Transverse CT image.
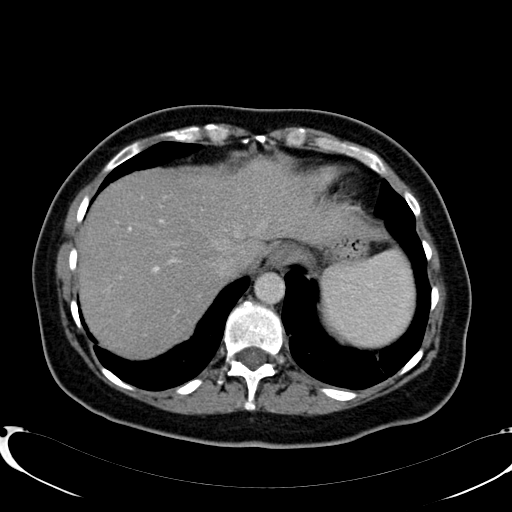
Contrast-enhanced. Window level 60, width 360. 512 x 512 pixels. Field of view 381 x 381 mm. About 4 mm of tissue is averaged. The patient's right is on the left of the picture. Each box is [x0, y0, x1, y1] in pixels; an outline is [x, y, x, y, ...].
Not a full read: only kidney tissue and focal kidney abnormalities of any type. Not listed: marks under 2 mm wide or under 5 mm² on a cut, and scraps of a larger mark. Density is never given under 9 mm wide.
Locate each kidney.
This slice is about 3 cm above the level of the kidneys and shows no kidney.
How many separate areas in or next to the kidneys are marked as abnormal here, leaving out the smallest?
None.